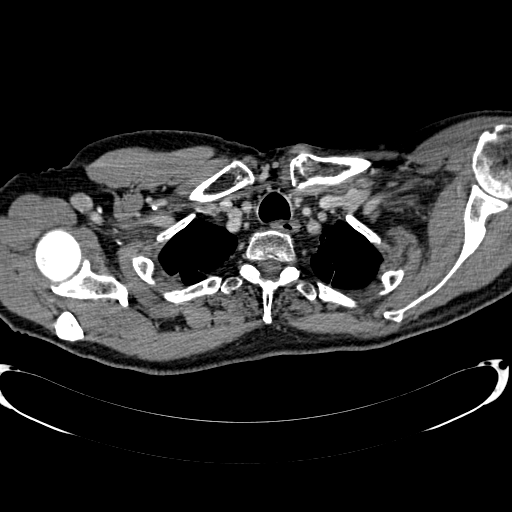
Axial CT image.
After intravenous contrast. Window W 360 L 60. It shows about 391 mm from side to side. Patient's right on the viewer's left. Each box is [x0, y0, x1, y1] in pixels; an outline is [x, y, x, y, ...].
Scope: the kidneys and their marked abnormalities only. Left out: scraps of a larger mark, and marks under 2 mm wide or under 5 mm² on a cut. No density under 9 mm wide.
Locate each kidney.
No kidney is on this slice, which lies about 27 cm above the level of the kidneys.
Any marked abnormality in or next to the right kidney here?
No.
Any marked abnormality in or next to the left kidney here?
No.